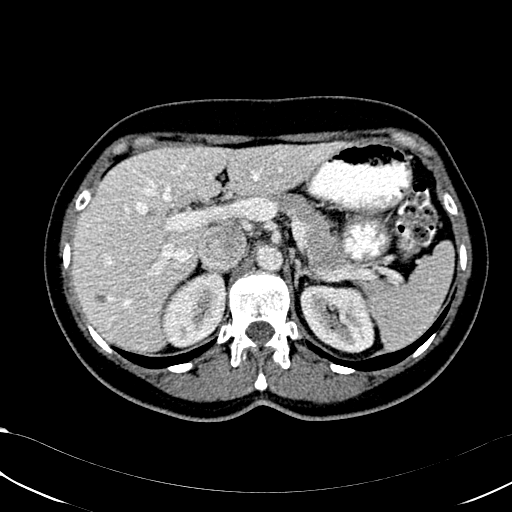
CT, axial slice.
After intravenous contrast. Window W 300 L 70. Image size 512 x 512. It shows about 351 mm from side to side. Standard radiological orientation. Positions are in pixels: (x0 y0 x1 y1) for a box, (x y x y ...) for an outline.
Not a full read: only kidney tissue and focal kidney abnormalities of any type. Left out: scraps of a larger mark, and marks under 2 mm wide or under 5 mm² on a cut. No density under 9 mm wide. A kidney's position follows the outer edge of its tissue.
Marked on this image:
Right kidney (161 272 228 349); the slice crosses its upper pole. Left kidney tissue: (298 284 377 355), at the level of its upper pole.
No focal abnormality is marked in either kidney on this image.